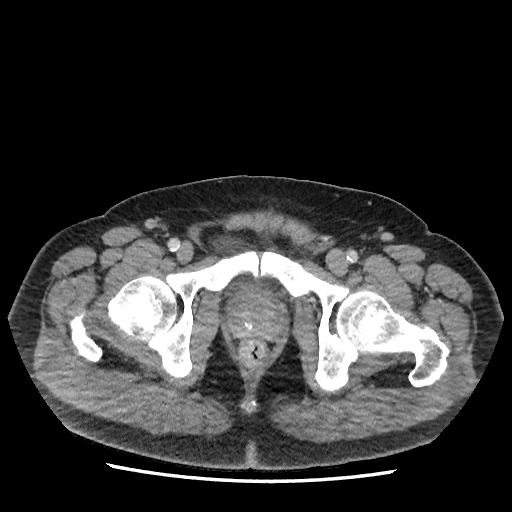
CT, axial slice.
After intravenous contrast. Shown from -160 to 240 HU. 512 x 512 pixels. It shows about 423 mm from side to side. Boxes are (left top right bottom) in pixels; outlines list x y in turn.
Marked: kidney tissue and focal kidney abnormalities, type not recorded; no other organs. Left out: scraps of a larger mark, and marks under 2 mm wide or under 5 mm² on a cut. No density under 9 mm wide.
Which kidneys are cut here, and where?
No kidney is on this slice, which lies about 15 cm below the level of the kidneys.
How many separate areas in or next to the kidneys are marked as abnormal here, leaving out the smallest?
None.